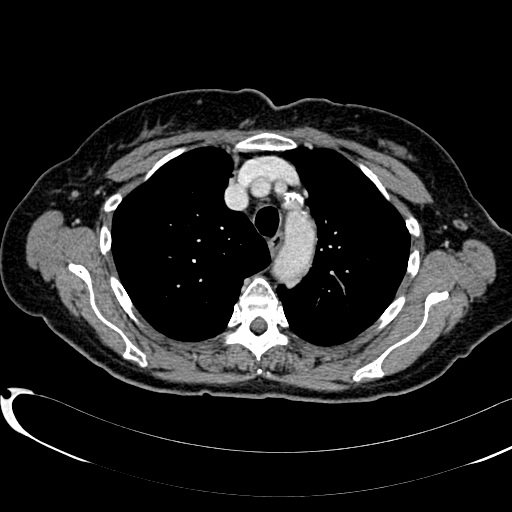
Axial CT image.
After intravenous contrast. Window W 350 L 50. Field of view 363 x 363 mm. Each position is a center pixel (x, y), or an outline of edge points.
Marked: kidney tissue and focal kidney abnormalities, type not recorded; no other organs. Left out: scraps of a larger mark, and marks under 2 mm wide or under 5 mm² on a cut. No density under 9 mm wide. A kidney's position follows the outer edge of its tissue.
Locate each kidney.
This slice is roughly 20 cm above the level of the kidneys and shows no kidney.
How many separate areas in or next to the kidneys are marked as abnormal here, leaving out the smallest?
None.